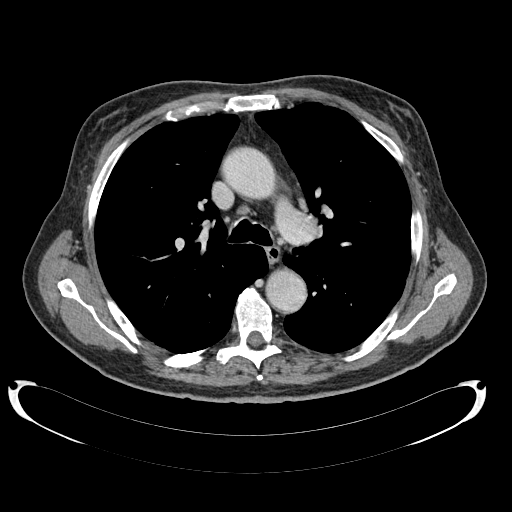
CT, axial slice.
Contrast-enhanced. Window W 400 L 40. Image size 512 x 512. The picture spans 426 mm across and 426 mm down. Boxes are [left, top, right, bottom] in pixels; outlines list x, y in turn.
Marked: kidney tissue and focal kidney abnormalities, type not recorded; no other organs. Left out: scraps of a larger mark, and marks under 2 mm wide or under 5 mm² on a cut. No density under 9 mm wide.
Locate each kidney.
This slice is about 17 cm above the level of the kidneys and shows no kidney.
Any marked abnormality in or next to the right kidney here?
No.
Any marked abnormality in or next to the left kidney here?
No.